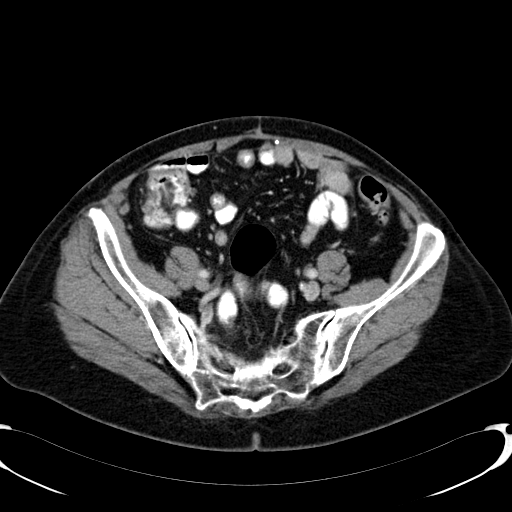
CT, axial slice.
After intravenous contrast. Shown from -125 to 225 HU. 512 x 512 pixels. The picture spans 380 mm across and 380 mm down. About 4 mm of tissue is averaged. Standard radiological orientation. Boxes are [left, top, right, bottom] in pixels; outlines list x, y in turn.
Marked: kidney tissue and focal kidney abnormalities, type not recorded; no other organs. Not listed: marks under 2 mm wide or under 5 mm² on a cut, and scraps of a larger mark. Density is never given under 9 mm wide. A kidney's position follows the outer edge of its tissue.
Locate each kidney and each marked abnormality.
The slice lies below the level of the kidneys, by about 8 cm; no kidney tissue is cut.